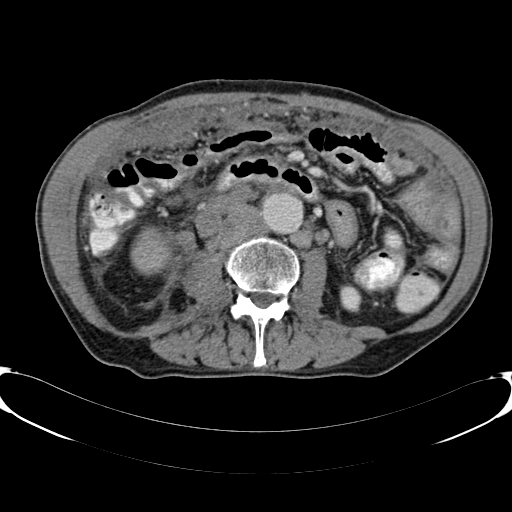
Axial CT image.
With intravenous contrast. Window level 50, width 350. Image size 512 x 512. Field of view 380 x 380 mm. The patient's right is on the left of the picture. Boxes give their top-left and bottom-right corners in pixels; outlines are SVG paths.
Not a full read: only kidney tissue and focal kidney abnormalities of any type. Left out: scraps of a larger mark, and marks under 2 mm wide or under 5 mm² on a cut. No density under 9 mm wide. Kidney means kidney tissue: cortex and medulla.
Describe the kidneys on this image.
The right renal parenchyma is at x1=130 y1=228 x2=175 y2=274. Left kidney x1=339 y1=284 x2=363 y2=313, cut through its lower third.
No abnormality is recorded in either kidney on this cut.